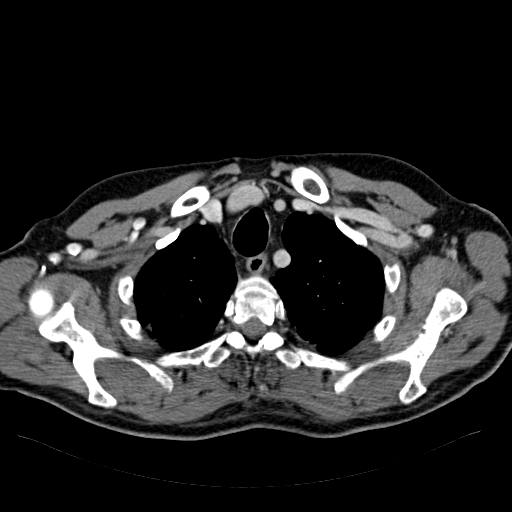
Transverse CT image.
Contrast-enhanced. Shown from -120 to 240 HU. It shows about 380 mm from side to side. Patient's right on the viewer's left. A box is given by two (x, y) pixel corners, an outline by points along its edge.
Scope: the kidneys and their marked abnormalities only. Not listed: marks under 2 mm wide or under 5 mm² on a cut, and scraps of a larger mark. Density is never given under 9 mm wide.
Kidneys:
This slice is roughly 24 cm above the level of the kidneys and shows no kidney.